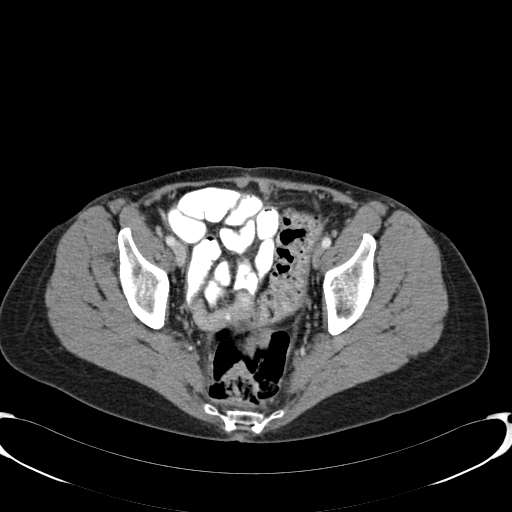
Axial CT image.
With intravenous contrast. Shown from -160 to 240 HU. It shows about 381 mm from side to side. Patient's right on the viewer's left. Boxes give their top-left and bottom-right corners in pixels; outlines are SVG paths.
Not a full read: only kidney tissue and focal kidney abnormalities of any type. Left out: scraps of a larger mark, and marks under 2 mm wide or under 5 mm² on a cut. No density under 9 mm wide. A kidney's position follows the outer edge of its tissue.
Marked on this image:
No kidney is on this slice, which lies roughly 14 cm below the level of the kidneys.